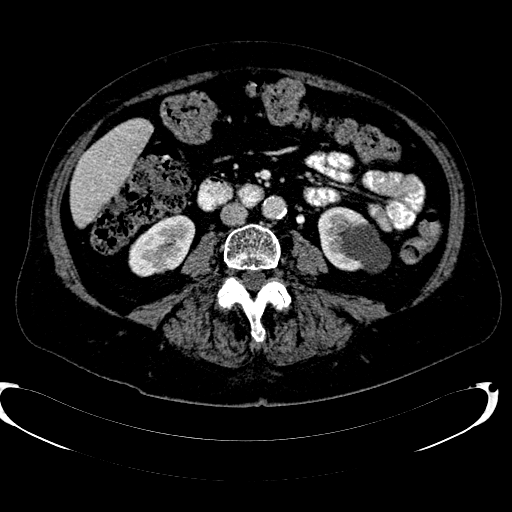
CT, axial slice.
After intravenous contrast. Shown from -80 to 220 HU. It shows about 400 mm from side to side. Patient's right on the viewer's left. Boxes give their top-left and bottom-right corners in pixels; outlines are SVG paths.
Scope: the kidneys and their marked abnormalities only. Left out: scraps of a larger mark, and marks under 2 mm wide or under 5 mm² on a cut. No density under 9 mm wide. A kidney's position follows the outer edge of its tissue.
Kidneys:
Right kidney x1=127 y1=213 x2=197 y2=278, cut through its lower pole. Left kidney tissue: outline M336 207H343L352 210L362 216L369 223L368 225L360 223L349 226L344 231L341 237V241L343 244V253L345 256L347 258L359 261L365 270L340 269L332 264L326 258L324 251L322 249L318 229V221L325 211Z, cut through its lower pole.
The left kidney has a focal abnormality of 43 mm, lateral part, outline M360 223L370 225V227L378 234L380 241L387 247L390 253V260L388 265L378 273H369L362 267L358 261L346 258L343 254V245L341 242V236L344 230L348 226Z; mean about 5 HU, near water density.
No focal abnormality is marked in the right kidney on this image.